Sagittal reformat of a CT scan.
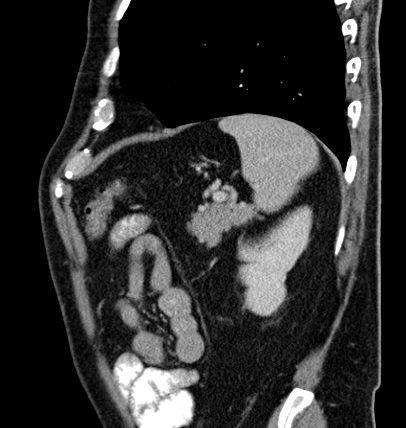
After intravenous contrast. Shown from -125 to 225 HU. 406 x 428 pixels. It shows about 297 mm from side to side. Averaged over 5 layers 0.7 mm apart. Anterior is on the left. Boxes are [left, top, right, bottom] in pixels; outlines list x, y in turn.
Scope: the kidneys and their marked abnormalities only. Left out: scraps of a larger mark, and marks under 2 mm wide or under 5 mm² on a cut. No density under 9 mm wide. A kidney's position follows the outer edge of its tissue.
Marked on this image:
Left kidney tissue: [236, 206, 314, 319].
The left kidney shows no marked focal lesion here.